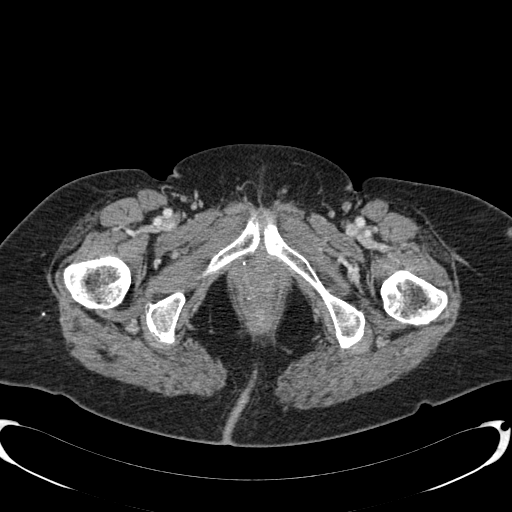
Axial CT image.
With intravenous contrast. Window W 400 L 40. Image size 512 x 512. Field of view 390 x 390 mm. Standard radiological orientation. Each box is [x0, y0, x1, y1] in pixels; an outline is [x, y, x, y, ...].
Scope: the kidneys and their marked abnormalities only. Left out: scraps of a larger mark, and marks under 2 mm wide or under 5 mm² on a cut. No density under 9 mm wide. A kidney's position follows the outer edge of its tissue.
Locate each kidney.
No kidney is on this slice, which lies roughly 21 cm below the level of the kidney.
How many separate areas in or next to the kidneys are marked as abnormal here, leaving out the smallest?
None.